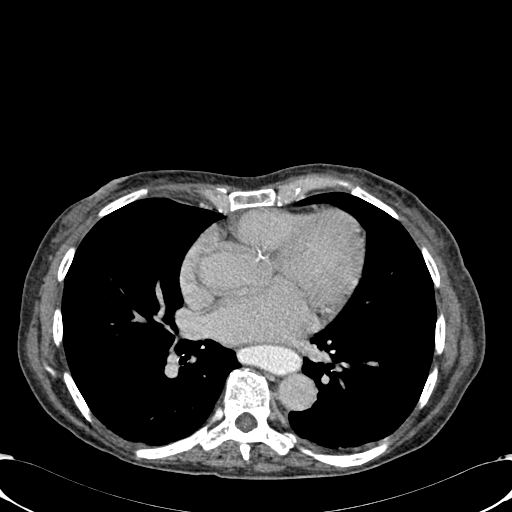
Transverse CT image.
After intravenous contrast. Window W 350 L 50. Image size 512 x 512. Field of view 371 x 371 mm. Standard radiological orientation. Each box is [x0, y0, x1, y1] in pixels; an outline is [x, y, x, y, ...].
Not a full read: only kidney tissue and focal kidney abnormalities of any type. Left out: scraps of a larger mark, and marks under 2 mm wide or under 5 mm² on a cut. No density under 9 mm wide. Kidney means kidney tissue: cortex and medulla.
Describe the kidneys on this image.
No kidney is on this slice, which lies about 15 cm above the level of the kidneys.